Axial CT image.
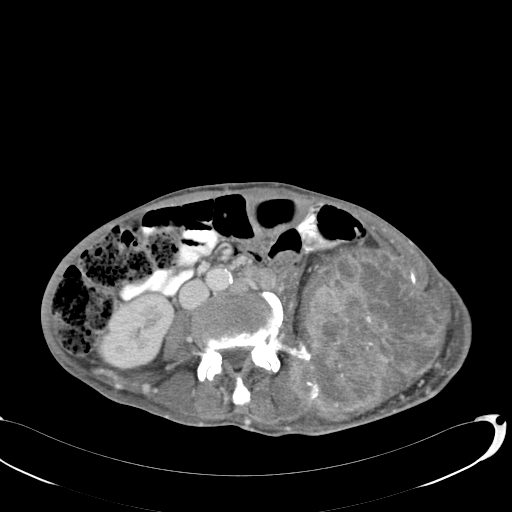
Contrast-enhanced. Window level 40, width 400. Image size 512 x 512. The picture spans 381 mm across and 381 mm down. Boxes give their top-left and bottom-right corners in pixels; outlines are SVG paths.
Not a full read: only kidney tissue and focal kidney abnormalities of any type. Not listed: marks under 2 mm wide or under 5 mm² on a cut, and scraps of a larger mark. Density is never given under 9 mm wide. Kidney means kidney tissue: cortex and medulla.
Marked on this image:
The right renal parenchyma is at x1=98 y1=293 x2=176 y2=369, cut through its lower pole. No left kidney on this image.
No focal abnormality is marked in the right kidney on this image.